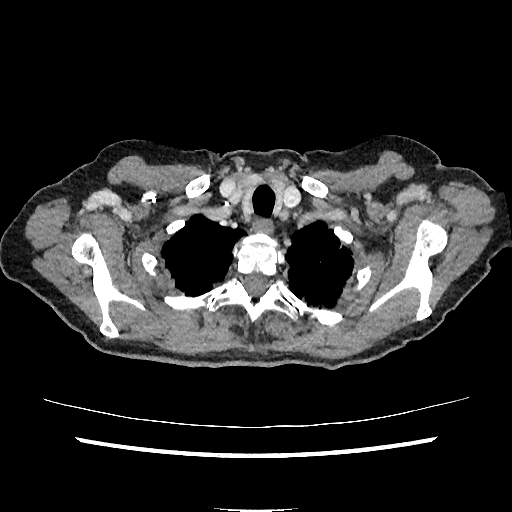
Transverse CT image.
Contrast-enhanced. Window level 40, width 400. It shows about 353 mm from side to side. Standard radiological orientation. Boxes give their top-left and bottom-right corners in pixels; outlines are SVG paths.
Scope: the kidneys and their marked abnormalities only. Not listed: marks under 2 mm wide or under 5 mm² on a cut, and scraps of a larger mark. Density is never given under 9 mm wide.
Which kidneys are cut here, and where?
The slice lies above the level of the kidneys, by roughly 23 cm; no kidney tissue is cut.
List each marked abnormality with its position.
None.